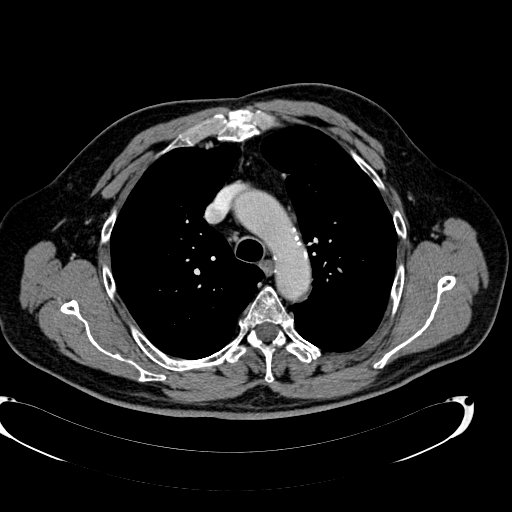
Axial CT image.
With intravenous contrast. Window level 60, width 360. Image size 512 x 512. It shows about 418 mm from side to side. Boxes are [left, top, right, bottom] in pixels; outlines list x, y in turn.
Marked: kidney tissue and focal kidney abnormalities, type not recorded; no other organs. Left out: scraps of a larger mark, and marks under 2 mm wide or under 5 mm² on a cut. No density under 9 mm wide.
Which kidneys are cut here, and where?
This slice is roughly 20 cm above the level of the kidneys and shows no kidney.
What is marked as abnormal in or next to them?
None.